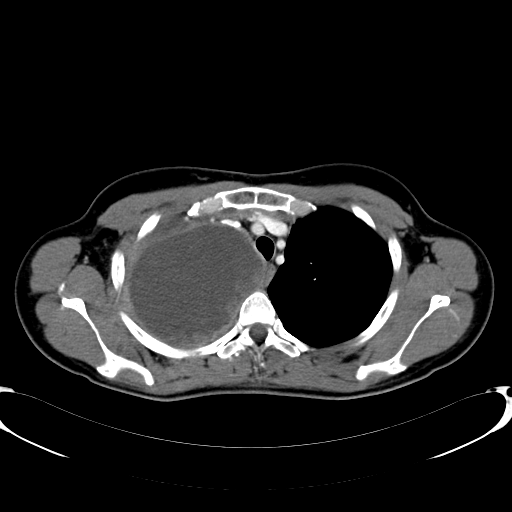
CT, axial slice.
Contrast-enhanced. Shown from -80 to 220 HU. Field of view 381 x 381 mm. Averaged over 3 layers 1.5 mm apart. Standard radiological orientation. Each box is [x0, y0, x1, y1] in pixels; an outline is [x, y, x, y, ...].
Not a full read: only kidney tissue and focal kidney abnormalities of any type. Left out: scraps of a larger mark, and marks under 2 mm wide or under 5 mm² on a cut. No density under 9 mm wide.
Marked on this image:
No kidney is on this slice, which lies roughly 21 cm above the level of the kidneys.